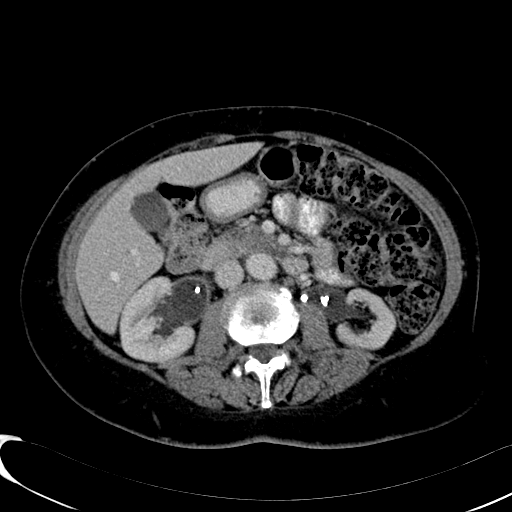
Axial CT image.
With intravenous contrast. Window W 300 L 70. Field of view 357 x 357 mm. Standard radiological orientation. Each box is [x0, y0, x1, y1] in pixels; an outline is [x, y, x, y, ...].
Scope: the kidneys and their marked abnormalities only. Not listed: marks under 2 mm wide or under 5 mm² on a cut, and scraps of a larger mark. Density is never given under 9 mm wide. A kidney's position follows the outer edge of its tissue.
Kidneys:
Right kidney tissue: outline [156, 277, 167, 277, 171, 281, 172, 290, 169, 292, 169, 294, 163, 297, 158, 303, 156, 303, 153, 306, 151, 314, 149, 315, 150, 316, 156, 318, 156, 323, 158, 324, 155, 329, 155, 333, 161, 334, 164, 337, 167, 337, 170, 336, 180, 326, 186, 325, 194, 330, 194, 340, 192, 341, 189, 349, 184, 353, 180, 354, 179, 356, 175, 357, 174, 359, 164, 361, 163, 363, 152, 363, 151, 361, 139, 360, 129, 356, 123, 349, 120, 338, 121, 316, 123, 313, 123, 308, 125, 307, 129, 298, 143, 284, 147, 283, 149, 280], at the level of its interpolar region. Left kidney tissue: outline [354, 288, 364, 288, 365, 290, 376, 294, 386, 303, 395, 316, 395, 332, 393, 332, 392, 337, 380, 349, 371, 350, 361, 349, 360, 347, 349, 346, 348, 344, 344, 343, 338, 338, 338, 324, 346, 323, 356, 333, 360, 334, 365, 331, 368, 331, 370, 327, 373, 325, 374, 320, 376, 319, 376, 317, 371, 313, 369, 309, 359, 302, 357, 301, 354, 303, 346, 303, 347, 294].
No focal abnormality is marked in either kidney on this image.